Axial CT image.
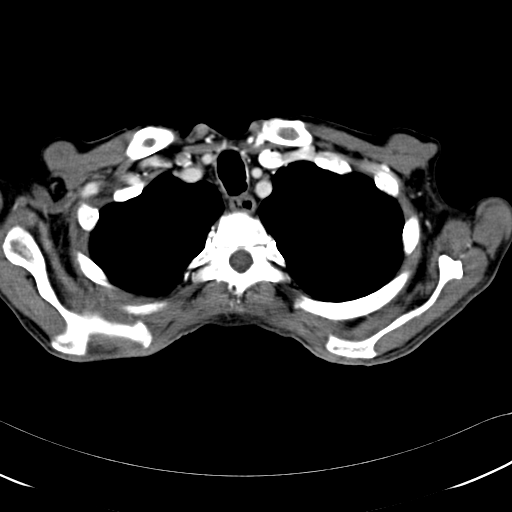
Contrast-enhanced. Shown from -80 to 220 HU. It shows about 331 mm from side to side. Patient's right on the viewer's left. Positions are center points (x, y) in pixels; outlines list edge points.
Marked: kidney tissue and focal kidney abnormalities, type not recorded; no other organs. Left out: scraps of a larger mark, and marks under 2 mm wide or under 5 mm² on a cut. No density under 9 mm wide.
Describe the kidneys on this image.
The slice lies above the level of the kidneys, by roughly 21 cm; no kidney tissue is cut.